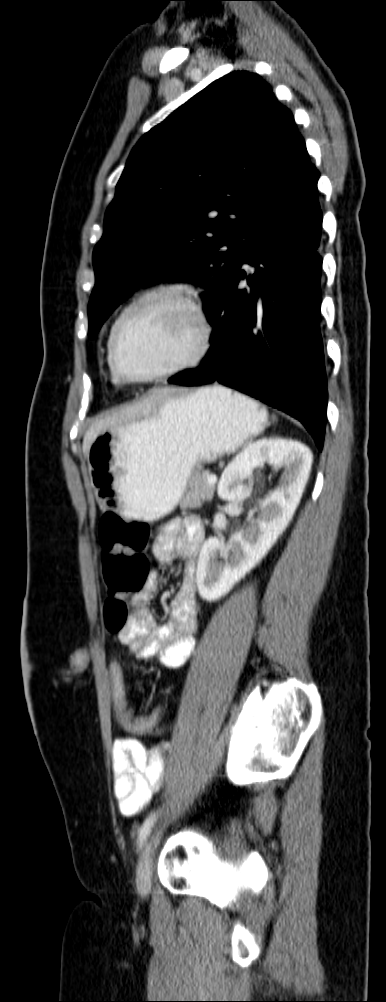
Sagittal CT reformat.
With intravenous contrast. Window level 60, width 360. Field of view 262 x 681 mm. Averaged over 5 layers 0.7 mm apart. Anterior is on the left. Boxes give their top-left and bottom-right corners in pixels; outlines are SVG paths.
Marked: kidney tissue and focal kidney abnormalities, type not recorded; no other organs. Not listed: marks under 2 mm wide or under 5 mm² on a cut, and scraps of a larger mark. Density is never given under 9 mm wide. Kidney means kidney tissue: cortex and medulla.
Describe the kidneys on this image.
The left renal parenchyma is at x1=194 y1=436 x2=315 y2=603.
No abnormality is recorded in the left kidney on this cut.